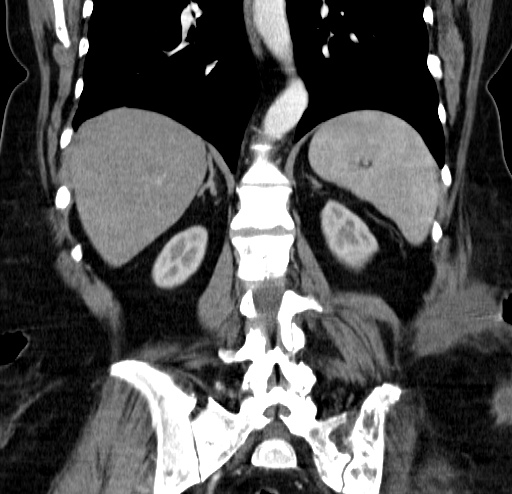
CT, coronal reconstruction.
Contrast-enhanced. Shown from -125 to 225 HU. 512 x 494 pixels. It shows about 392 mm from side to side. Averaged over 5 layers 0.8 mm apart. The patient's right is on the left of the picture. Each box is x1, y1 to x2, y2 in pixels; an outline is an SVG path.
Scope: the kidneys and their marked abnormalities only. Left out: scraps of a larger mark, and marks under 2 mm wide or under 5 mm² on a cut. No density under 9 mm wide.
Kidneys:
Right kidney tissue: x1=151 y1=223 x2=210 y2=291. The left renal parenchyma is at x1=319 y1=198 x2=380 y2=269.
No abnormality is recorded in either kidney on this cut.